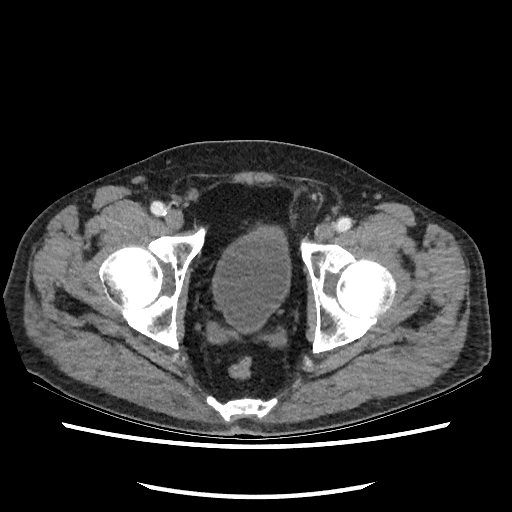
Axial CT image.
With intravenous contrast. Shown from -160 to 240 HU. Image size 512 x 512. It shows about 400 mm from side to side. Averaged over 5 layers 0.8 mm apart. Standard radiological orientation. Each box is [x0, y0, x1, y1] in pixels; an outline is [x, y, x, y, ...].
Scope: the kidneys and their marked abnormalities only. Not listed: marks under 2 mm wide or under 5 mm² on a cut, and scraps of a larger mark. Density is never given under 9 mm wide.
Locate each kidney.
The slice lies below the level of the kidneys, by about 17 cm; no kidney tissue is cut.
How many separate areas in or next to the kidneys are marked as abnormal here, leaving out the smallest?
None.